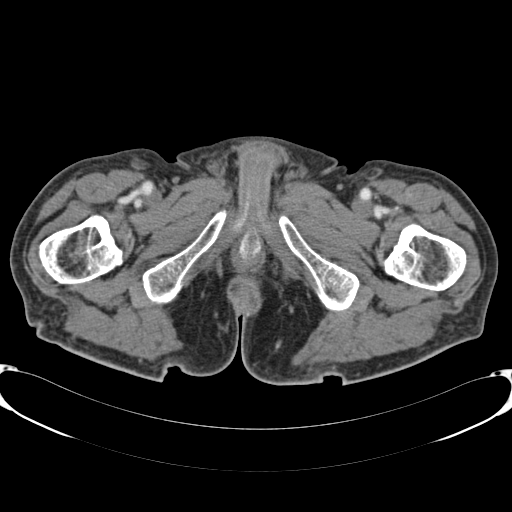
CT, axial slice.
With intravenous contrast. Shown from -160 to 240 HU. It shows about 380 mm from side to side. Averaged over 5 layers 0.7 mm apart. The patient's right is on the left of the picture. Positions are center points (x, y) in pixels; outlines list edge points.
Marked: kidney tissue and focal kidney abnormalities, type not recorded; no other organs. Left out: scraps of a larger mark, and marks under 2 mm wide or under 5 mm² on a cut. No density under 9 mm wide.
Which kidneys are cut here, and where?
This slice is roughly 25 cm below the level of the kidneys and shows no kidney.
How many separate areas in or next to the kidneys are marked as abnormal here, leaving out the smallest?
None.